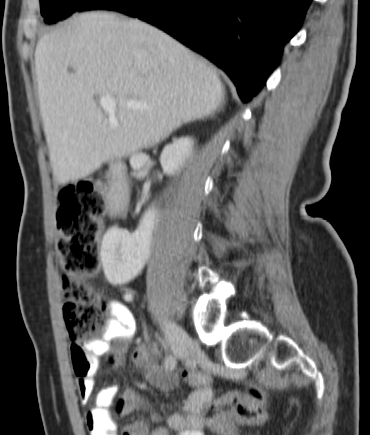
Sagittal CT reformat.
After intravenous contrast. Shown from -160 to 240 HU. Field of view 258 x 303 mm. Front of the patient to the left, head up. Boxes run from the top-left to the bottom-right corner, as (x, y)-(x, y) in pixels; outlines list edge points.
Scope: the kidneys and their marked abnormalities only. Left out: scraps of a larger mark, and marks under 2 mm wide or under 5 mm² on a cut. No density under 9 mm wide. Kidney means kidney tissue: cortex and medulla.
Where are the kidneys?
Right kidney tissue: in two parts, outline (154, 202) (157, 207) (157, 223) (155, 226) (155, 232) (152, 239) (152, 245) (147, 262) (139, 273) (125, 284) (114, 285) (110, 283) (106, 278) (104, 270) (101, 265) (101, 245) (103, 236) (112, 227) (117, 227) (120, 230) (129, 233) (134, 232) (139, 226) (145, 212) and outline (181, 137) (189, 137) (194, 140) (194, 148) (192, 150) (192, 153) (189, 158) (177, 170) (172, 174) (166, 174) (164, 172) (161, 164) (162, 152) (164, 148) (172, 141) (178, 140).
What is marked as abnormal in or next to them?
The right kidney shows no marked focal lesion here.